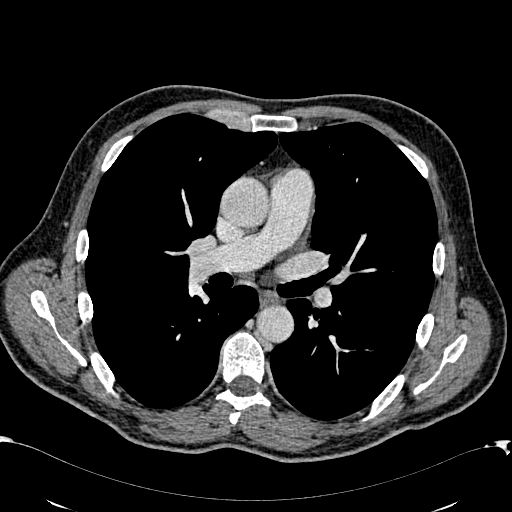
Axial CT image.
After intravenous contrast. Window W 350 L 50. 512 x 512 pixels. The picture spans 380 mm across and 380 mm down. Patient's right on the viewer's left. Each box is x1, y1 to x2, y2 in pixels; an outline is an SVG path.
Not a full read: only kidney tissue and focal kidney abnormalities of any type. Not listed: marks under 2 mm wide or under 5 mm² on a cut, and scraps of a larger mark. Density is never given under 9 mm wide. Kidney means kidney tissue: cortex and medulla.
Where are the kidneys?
This slice is about 12 cm above the level of the kidneys and shows no kidney.
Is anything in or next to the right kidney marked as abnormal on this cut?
No.
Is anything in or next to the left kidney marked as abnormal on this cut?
No.